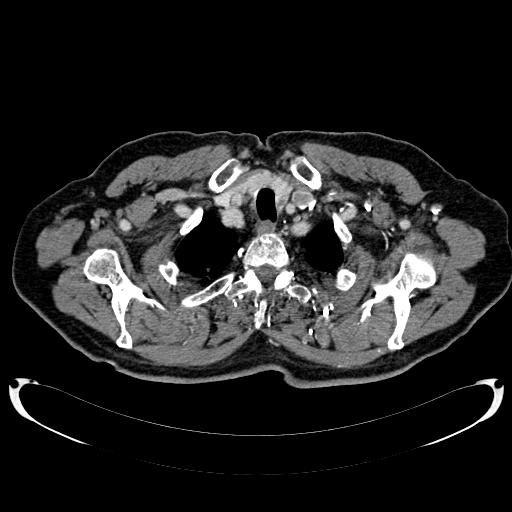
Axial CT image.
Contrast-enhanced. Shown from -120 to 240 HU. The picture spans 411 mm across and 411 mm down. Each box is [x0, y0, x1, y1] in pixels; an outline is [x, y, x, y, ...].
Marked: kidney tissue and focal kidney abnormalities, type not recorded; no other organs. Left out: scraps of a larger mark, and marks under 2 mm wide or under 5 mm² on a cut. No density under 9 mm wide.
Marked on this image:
This slice is roughly 25 cm above the level of the kidneys and shows no kidney.